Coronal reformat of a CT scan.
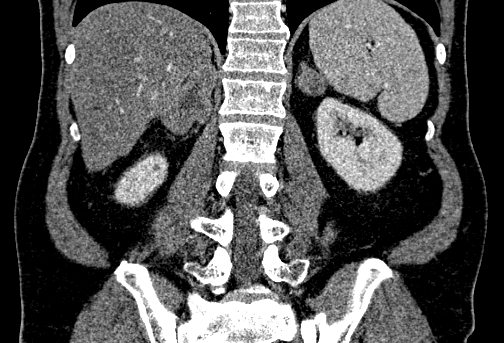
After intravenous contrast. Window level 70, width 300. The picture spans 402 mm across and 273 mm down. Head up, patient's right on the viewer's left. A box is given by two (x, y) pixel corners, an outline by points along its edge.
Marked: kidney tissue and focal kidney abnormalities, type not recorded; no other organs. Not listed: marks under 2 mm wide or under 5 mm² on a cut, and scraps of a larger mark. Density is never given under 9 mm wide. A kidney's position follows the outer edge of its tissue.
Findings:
Right kidney (114, 153)-(169, 207). Left kidney tissue: (315, 96)-(405, 192).
No focal abnormality is recorded in either kidney on this cut.